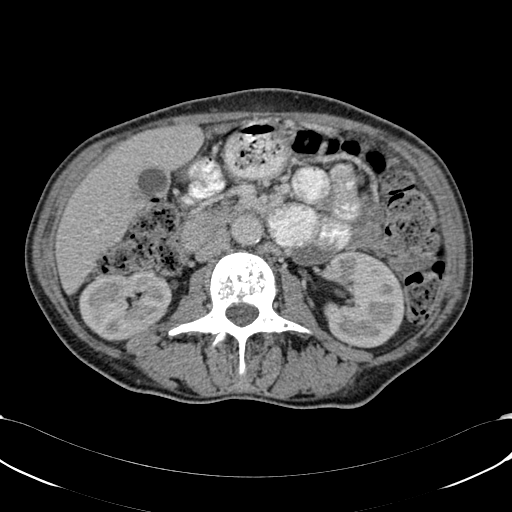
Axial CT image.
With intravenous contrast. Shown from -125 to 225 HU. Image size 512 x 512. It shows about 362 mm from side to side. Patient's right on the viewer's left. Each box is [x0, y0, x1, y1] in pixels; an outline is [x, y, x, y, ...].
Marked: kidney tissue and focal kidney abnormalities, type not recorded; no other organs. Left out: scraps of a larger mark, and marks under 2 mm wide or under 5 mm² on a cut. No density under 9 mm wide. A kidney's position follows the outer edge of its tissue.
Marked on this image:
The right renal parenchyma is at [78, 269, 174, 342]. Left kidney tissue: [323, 251, 406, 350], at the level of its mid portion.
No focal abnormality is marked in either kidney on this image.